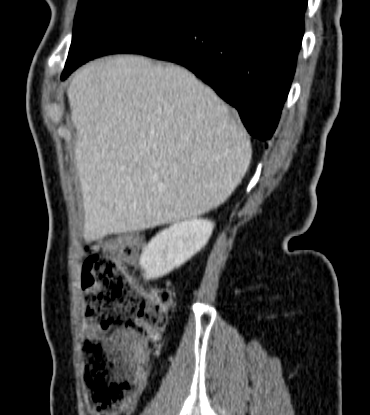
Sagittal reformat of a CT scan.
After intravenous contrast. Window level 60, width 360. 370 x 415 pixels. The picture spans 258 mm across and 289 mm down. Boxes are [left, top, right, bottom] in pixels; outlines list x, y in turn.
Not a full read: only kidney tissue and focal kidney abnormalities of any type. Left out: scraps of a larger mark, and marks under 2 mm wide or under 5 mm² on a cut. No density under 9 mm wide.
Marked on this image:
Right kidney tissue: [137, 217, 214, 280].